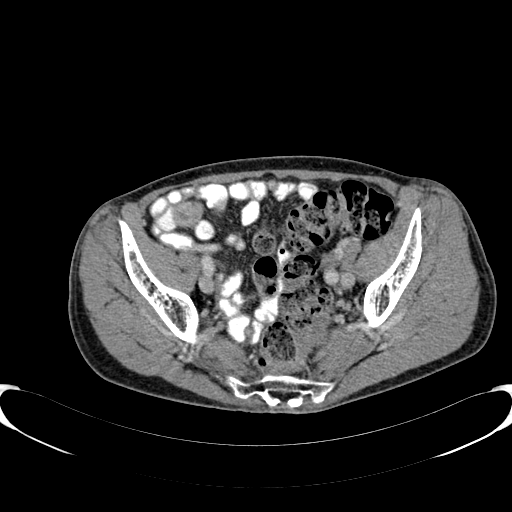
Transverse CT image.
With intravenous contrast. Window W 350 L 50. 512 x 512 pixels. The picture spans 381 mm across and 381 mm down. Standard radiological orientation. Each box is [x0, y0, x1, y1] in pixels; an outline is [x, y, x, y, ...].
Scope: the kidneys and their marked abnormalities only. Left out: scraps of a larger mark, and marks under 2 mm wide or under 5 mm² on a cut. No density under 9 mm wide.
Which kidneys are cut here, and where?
This slice is about 8 cm below the level of the kidneys and shows no kidney.
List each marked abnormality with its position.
None.